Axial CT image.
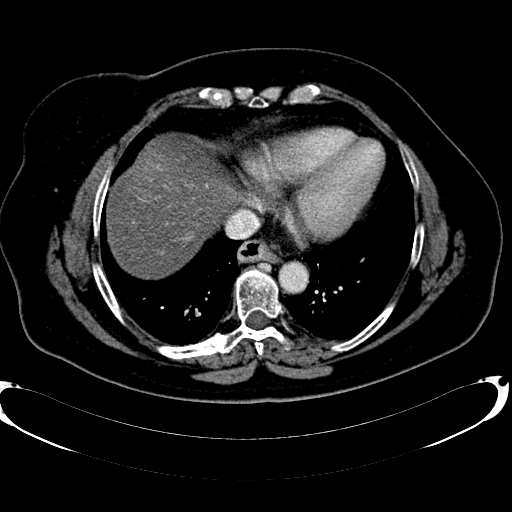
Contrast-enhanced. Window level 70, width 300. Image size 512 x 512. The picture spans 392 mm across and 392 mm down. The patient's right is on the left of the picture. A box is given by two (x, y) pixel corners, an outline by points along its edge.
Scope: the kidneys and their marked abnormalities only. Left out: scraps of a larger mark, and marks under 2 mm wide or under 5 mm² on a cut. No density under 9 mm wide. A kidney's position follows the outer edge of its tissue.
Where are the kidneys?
This slice is roughly 8 cm above the level of the kidneys and shows no kidney.
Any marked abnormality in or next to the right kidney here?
No.
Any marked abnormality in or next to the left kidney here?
No.